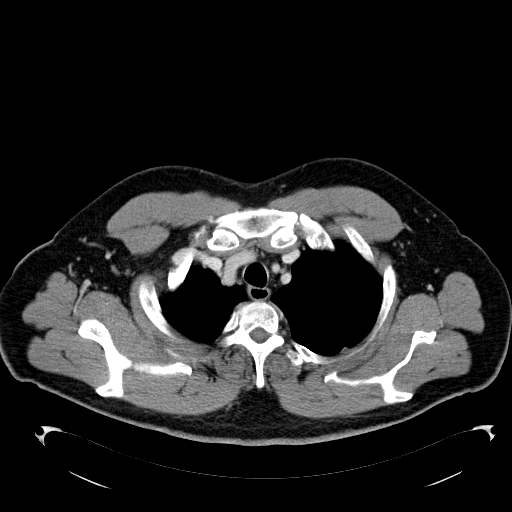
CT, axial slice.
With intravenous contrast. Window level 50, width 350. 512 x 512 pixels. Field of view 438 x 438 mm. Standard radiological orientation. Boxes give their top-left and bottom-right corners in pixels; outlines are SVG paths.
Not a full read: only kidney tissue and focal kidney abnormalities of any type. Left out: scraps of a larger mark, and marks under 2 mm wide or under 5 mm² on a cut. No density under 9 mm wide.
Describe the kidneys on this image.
The slice lies above the level of the kidneys, by roughly 25 cm; no kidney tissue is cut.